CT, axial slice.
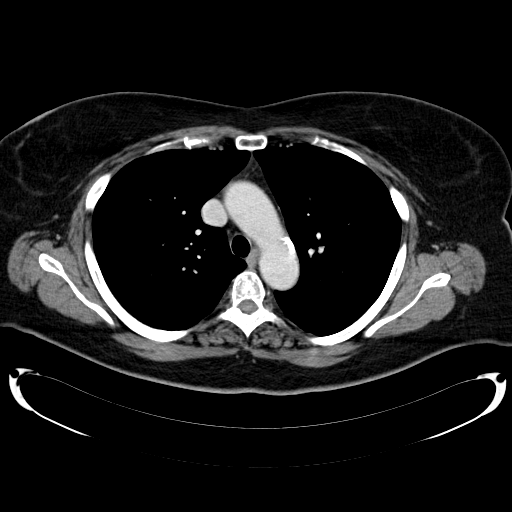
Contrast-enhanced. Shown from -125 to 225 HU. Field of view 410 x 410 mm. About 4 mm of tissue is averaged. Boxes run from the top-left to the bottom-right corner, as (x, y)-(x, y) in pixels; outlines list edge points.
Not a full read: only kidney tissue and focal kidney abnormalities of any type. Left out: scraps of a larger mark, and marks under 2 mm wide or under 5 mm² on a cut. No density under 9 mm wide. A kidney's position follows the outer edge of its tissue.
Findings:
The slice lies above the level of the kidney, by about 24 cm; no kidney tissue is cut.